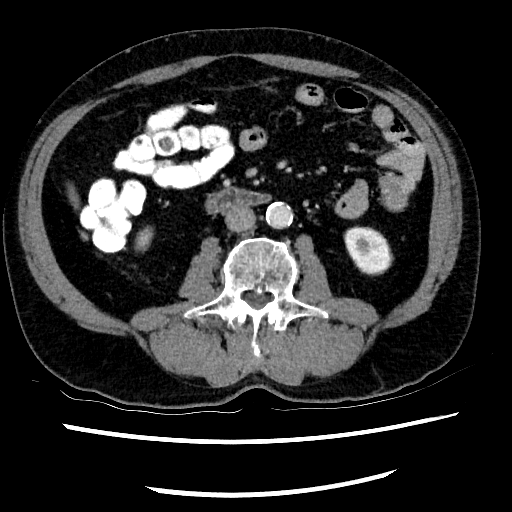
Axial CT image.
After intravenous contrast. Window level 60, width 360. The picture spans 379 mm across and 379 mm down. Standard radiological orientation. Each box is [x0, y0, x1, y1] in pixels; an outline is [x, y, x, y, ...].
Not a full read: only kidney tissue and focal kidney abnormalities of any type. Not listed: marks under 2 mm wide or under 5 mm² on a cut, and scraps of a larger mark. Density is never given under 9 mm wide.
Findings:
The right renal parenchyma is at [134, 225, 155, 251]. The left renal parenchyma is at [344, 225, 394, 276], cut through its lower pole.
- The left kidney has a lesion of 0.7 x 0.5 cm, at [357, 238, 368, 247].
The right kidney shows no marked lesion here.